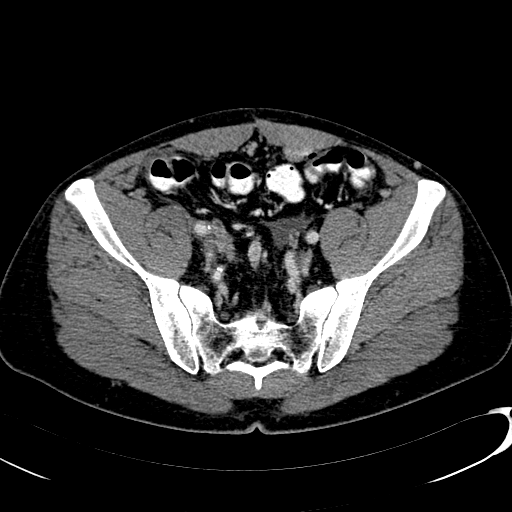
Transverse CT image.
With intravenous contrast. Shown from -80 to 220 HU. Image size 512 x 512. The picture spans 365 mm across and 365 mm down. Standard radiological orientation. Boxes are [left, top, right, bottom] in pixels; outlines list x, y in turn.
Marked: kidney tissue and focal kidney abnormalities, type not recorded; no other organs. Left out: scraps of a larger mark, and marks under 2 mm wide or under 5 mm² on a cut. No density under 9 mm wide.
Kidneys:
This slice is roughly 11 cm below the level of the kidneys and shows no kidney.